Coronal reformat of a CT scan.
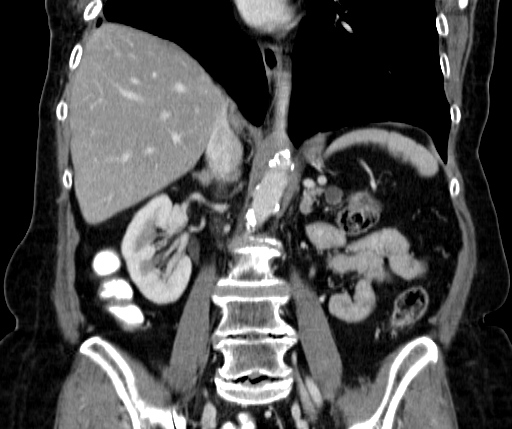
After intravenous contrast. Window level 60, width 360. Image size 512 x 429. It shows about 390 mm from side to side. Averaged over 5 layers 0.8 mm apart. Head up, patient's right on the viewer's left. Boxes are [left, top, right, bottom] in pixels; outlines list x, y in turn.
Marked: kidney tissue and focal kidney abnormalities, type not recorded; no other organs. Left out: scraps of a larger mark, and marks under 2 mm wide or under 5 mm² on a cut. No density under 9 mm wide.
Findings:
The right renal parenchyma is at [120, 192, 193, 307]. No left kidney on this image.